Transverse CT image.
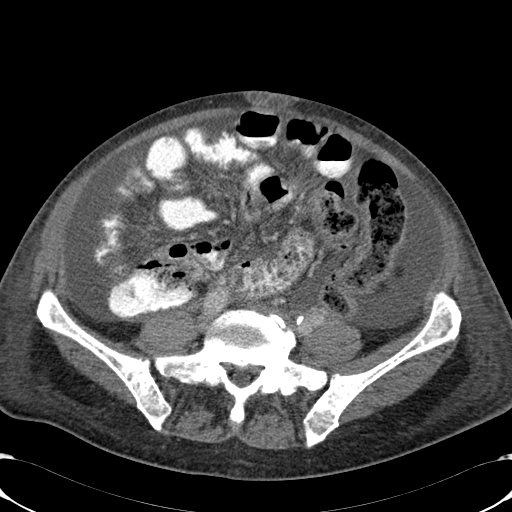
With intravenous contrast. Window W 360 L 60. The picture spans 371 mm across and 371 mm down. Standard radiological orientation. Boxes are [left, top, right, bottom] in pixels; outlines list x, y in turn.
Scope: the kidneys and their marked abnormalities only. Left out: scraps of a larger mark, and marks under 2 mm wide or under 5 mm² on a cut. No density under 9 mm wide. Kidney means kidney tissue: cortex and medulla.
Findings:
This slice is roughly 4 cm below the level of the kidneys and shows no kidney.